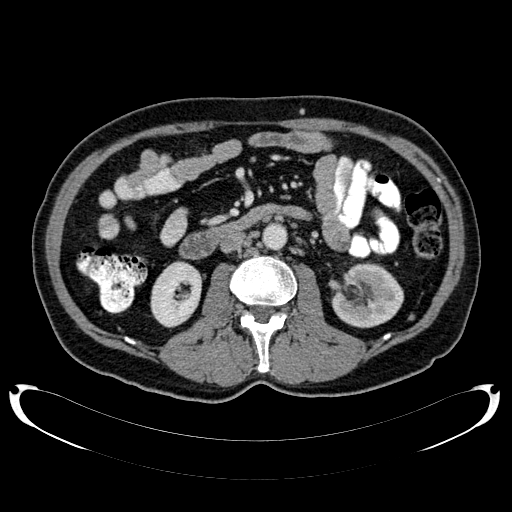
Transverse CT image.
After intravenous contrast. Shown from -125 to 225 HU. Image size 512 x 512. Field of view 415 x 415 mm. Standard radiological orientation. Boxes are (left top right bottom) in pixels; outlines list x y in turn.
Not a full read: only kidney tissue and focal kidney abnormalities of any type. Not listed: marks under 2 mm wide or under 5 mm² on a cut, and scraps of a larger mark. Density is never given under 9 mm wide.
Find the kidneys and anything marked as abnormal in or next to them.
Right kidney tissue: (150 261 204 329). The left renal parenchyma is at (330 261 405 329).
Lesion in the left renal pelvis, at (328 278 341 290); only its edge is cut here.
No focal abnormality is recorded in the right kidney on this cut.